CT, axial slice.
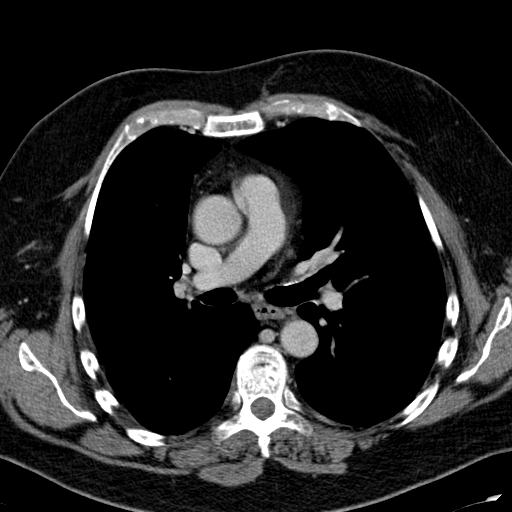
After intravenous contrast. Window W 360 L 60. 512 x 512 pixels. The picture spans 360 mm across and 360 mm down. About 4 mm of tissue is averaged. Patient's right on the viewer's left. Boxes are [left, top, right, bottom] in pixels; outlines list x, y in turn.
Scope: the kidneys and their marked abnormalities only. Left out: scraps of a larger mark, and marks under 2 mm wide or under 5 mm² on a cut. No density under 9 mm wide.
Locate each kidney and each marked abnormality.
The slice lies above the level of the kidneys, by about 15 cm; no kidney tissue is cut.